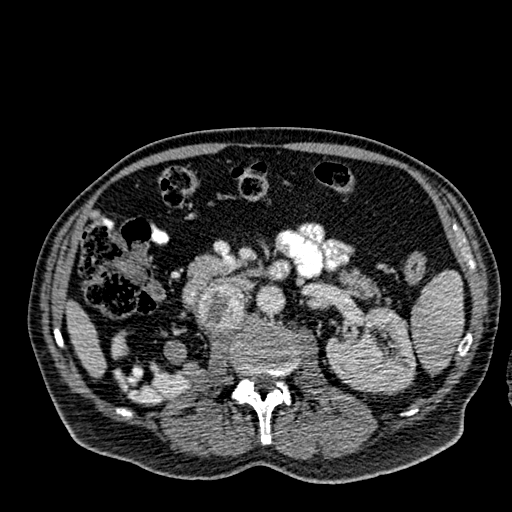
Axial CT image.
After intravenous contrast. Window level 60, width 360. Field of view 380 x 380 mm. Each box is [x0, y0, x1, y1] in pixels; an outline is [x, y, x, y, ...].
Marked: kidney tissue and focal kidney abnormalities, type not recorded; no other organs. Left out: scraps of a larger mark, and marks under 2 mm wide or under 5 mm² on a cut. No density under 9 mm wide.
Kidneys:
The right renal parenchyma is at [194, 282, 246, 336]; the outlined structure lies near the midline and may not be kidney. Left kidney [325, 306, 418, 395], cut through its mid portion.
The right kidney shows no marked focal lesion here.